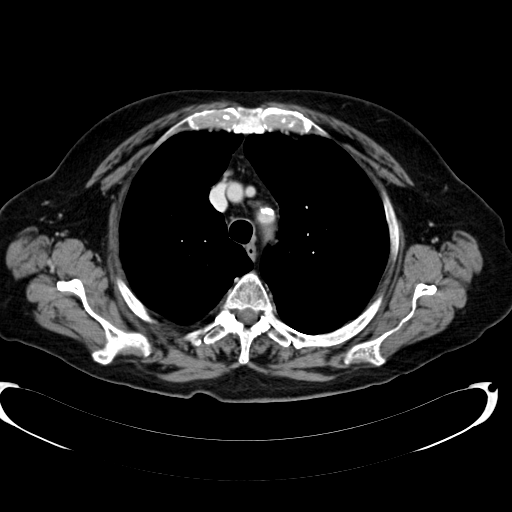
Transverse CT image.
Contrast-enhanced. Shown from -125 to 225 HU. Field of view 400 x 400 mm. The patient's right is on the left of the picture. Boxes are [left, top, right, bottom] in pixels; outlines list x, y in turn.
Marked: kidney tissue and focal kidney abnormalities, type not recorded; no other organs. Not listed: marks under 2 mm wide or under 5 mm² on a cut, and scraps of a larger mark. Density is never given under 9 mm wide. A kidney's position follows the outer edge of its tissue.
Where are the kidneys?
No kidney is on this slice, which lies roughly 24 cm above the level of the kidneys.
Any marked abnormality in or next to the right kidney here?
No.
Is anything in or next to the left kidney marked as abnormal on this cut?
No.